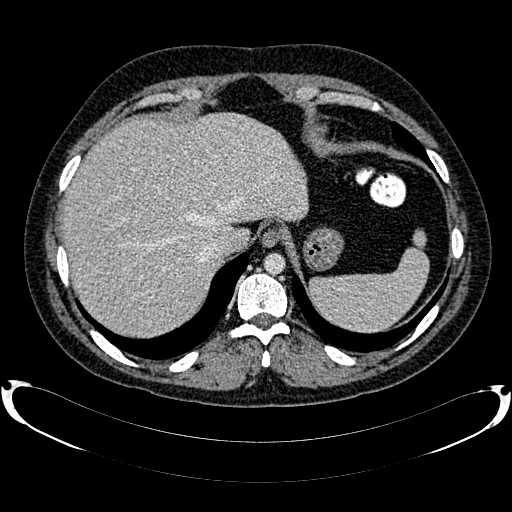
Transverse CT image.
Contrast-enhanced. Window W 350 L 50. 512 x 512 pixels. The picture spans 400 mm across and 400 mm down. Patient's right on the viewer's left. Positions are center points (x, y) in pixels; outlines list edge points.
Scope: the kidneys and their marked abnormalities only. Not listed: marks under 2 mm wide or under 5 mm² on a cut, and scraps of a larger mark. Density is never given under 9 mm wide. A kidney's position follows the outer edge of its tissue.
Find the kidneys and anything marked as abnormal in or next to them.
The slice lies above the level of the kidneys, by about 6 cm; no kidney tissue is cut.